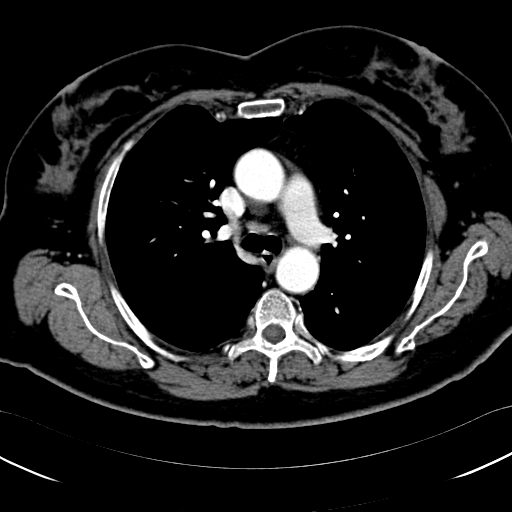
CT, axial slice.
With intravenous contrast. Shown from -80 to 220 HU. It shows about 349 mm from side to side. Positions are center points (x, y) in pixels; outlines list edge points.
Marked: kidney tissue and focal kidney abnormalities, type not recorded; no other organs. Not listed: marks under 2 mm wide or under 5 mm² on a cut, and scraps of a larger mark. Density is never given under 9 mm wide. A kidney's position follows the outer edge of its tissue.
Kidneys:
No kidney is on this slice, which lies roughly 13 cm above the level of the kidneys.